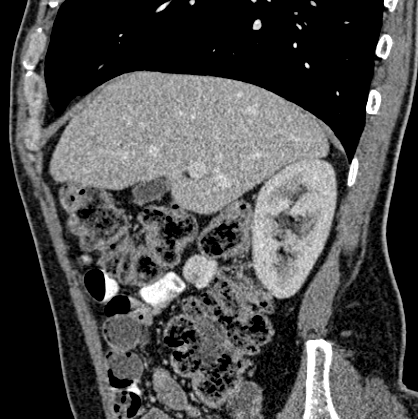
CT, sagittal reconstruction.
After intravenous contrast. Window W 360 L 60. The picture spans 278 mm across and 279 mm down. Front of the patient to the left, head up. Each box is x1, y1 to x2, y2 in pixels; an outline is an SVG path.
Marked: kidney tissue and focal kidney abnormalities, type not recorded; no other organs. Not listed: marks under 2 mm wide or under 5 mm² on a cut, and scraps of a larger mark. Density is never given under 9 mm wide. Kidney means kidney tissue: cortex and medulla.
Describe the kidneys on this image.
Right kidney tissue: x1=251 y1=158 x2=339 y2=302.
No focal abnormality is recorded in the right kidney on this cut.